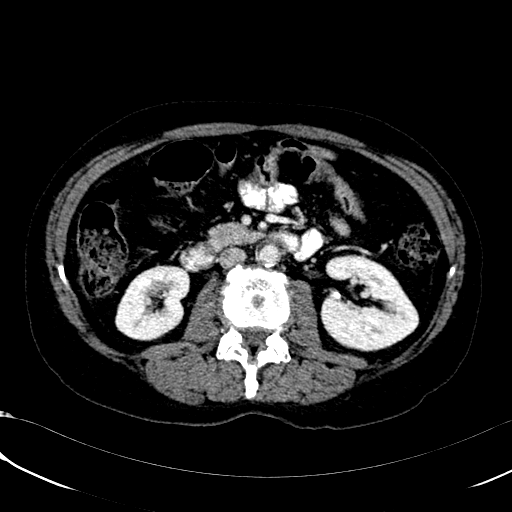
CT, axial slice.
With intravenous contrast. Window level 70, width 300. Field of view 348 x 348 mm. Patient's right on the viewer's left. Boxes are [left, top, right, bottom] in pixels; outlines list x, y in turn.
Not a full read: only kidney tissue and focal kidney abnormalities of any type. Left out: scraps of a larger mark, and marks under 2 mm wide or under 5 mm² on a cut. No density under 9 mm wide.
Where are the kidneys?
The right renal parenchyma is at [113, 264, 192, 343], at the level of its lower pole. Left kidney [319, 255, 421, 352], cut through its interpolar region.
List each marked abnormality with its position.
No focal abnormality is marked in either kidney on this image.